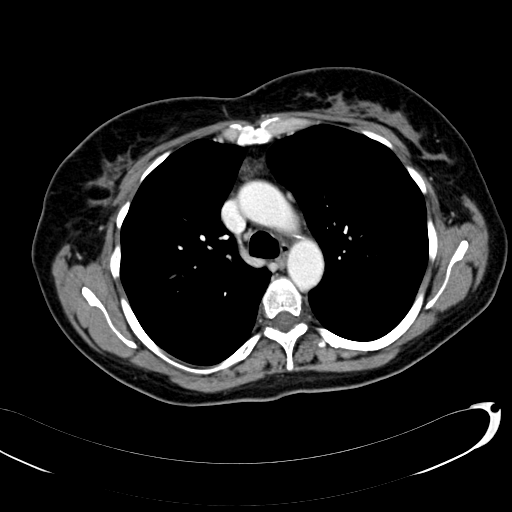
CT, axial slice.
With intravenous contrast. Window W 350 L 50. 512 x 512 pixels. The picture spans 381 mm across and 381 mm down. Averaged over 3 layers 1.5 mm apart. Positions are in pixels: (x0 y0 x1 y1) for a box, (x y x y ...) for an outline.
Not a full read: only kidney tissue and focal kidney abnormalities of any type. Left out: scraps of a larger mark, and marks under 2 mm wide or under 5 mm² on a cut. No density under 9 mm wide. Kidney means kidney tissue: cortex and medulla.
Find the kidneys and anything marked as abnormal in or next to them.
This slice is roughly 19 cm above the level of the kidneys and shows no kidney.